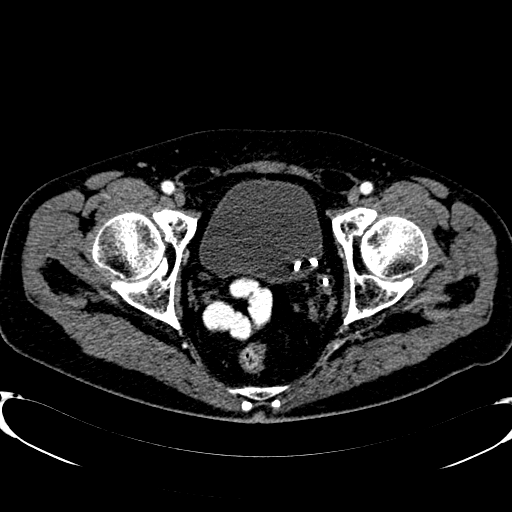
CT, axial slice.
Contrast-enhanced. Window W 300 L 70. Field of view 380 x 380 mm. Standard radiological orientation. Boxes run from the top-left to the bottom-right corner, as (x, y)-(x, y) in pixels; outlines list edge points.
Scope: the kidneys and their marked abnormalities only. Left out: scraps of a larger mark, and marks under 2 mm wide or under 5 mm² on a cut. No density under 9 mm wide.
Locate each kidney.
The slice lies below the level of the kidneys, by about 18 cm; no kidney tissue is cut.
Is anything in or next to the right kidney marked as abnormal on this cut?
No.
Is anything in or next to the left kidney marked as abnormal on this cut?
No.